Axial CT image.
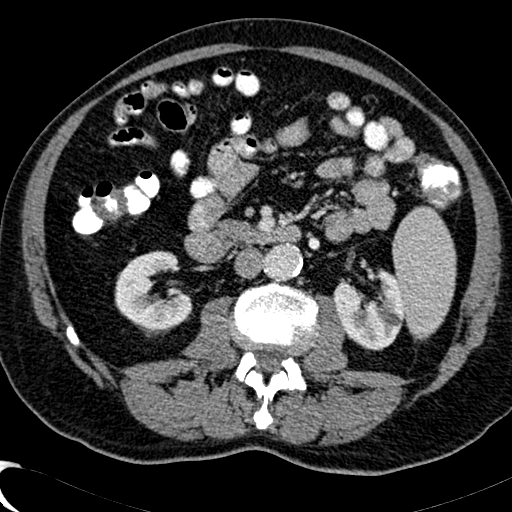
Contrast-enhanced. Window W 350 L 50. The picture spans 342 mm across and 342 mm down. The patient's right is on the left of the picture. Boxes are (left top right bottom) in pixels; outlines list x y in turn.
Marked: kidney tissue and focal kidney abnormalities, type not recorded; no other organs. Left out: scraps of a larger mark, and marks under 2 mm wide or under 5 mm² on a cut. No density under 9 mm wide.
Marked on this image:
Right kidney tissue: (113 249 194 333). Left kidney tissue: outline (380 271 390 274 399 287 402 300 403 319 400 319 393 312 389 314 385 318 385 319 393 325 399 325 399 331 392 343 388 346 385 348 371 350 359 344 348 335 339 316 339 312 333 294 338 285 348 283 358 292 359 301 363 307 375 306 382 300 380 288 381 285 379 278), cut through its mid portion.
[{"finding": "focal lesion", "kidney": "left", "site": "lateral part", "size": "12 x 8 mm", "location": "(384 311 404 327)"}]
No focal abnormality is marked in the right kidney on this image.